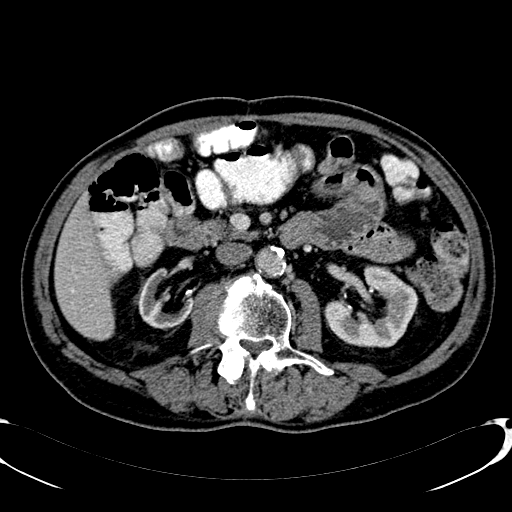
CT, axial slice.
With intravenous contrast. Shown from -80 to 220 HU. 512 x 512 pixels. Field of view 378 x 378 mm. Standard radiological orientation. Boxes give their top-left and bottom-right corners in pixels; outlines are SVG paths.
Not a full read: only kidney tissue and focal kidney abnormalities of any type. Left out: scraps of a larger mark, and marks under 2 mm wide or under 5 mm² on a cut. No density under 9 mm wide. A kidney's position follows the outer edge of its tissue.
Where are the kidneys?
Right kidney x1=137 y1=267 x2=196 y2=331, cut through its mid portion. Left kidney tissue: x1=323 y1=265 x2=420 y2=349, at the level of its mid portion.
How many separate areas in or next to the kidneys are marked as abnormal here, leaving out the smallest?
None.
No focal lesion is recorded in either kidney on this cut.